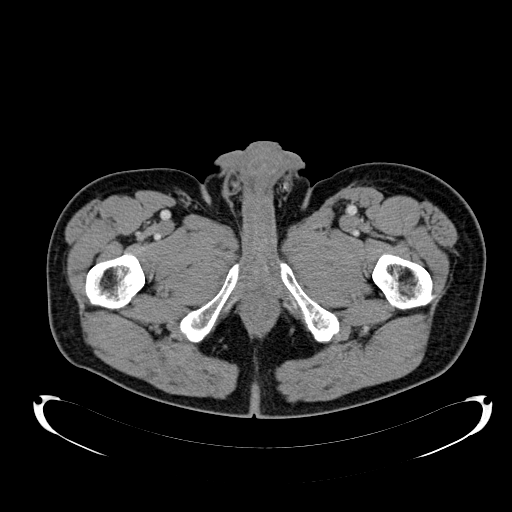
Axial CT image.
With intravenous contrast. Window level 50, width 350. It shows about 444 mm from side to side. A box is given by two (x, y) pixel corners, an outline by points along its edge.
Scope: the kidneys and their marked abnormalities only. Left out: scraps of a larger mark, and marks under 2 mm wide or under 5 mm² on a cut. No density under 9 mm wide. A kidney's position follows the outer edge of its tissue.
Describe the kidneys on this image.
The slice lies below the level of the kidneys, by about 23 cm; no kidney tissue is cut.